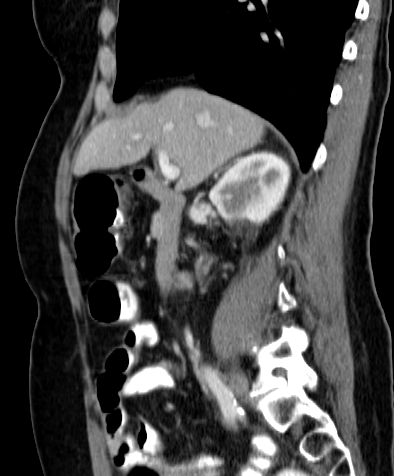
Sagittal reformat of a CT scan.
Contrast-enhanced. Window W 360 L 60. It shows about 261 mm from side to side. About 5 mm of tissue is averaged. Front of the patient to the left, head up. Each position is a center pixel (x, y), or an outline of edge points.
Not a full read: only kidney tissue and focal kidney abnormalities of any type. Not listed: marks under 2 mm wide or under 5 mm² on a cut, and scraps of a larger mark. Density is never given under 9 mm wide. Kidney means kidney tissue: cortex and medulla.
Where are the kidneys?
Right kidney tissue: outline (253, 152) (275, 152) (286, 161) (291, 175) (288, 188) (280, 206) (266, 219) (263, 226) (255, 233) (253, 239) (245, 240) (243, 236) (239, 235) (239, 232) (234, 231) (229, 227) (229, 223) (234, 223) (236, 220) (233, 218) (230, 218) (226, 220) (220, 215) (210, 197) (210, 191) (221, 176) (232, 165).
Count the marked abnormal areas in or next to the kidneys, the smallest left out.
One.
- 7 x 4 mm focal lesion of the right kidney, anterior middle third, at center (231, 220).